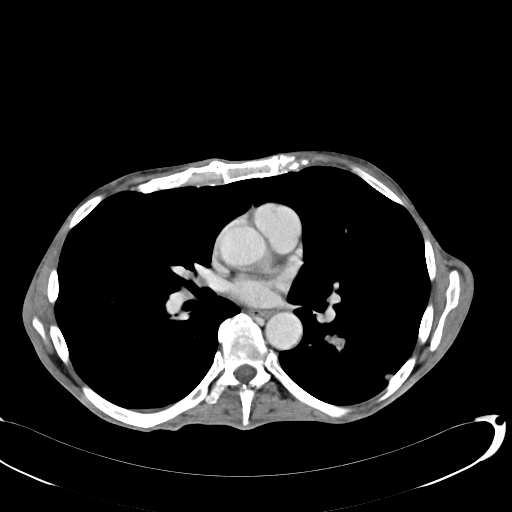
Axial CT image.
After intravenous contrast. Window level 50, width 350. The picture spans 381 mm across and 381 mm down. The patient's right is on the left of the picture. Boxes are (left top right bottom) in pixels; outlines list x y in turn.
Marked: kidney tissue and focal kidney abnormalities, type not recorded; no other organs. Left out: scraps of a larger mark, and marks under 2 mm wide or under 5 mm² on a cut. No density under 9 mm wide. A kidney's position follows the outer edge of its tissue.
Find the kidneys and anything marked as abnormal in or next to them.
This slice is roughly 18 cm above the level of the kidney and shows no kidney.